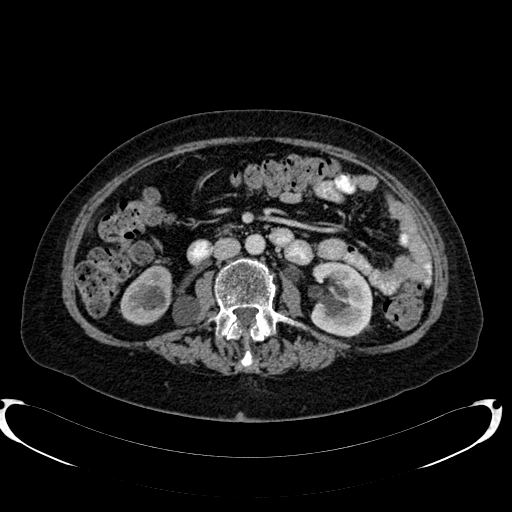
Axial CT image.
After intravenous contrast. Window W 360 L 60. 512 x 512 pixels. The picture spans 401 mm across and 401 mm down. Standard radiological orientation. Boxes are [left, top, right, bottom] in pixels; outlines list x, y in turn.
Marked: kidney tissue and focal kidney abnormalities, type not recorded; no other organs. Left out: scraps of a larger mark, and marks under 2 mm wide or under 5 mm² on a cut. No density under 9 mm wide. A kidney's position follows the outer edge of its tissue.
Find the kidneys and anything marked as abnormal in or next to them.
The right renal parenchyma is at [118, 264, 173, 326], cut through its lower pole. The left renal parenchyma is at [310, 261, 375, 338].
No focal abnormality is recorded in either kidney on this cut.